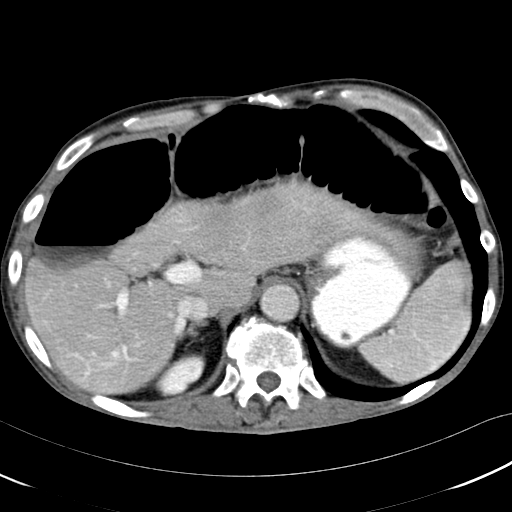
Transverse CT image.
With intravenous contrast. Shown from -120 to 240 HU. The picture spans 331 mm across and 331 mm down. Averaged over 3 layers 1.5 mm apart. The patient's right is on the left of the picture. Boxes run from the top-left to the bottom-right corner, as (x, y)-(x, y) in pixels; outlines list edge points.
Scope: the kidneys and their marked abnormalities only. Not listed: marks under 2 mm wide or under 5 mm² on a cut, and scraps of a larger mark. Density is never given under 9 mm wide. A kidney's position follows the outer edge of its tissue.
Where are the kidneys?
Right kidney (159, 355)-(205, 396); the slice crosses its upper pole. The left kidney is not seen on this cut.
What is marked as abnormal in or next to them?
The right kidney shows no marked focal abnormality here.